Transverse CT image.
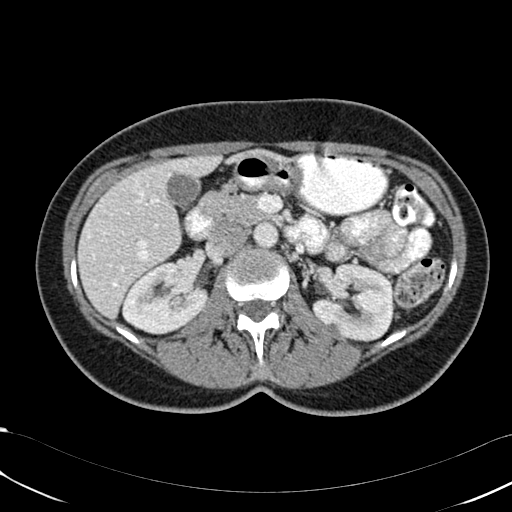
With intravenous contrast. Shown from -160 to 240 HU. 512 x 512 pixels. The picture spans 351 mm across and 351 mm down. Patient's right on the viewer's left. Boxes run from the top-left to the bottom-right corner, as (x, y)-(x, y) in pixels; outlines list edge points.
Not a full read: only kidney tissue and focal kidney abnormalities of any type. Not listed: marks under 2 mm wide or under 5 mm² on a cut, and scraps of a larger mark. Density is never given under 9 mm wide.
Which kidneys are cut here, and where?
Right kidney tissue: outline (185, 258) (193, 258) (196, 264) (197, 276) (194, 279) (193, 288) (196, 289) (197, 287) (200, 287) (201, 289) (206, 290) (206, 303) (204, 304) (204, 308) (193, 319) (186, 322) (177, 330) (169, 331) (166, 334) (150, 334) (146, 331) (134, 327) (129, 322) (125, 321) (123, 317) (123, 307) (125, 298) (127, 297) (131, 287) (138, 282) (144, 274) (148, 273) (153, 268) (158, 267) (162, 264) (174, 263), cut through its middle third. Left kidney tissue: outline (344, 264) (356, 264) (362, 265) (363, 267) (371, 268) (377, 273) (382, 274) (391, 283) (393, 318) (391, 324) (389, 325) (387, 333) (382, 337) (377, 338) (376, 340) (363, 341) (347, 338) (339, 333) (339, 329) (334, 323) (329, 323) (326, 325) (314, 312) (314, 303) (317, 300) (330, 300) (331, 302) (340, 305) (348, 314) (358, 315) (360, 313) (359, 310) (354, 305) (354, 298) (360, 291) (359, 290) (354, 289) (354, 287) (350, 286) (349, 284) (341, 282) (338, 279) (337, 275) (335, 273) (337, 272) (337, 268) (340, 265), at the level of its middle third.
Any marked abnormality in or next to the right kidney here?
No. The right kidney shows no marked focal lesion here.
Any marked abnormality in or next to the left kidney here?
Yes. Focal lesion of the left kidney, at (327, 322)-(340, 334); seen only at its margin on this cut.